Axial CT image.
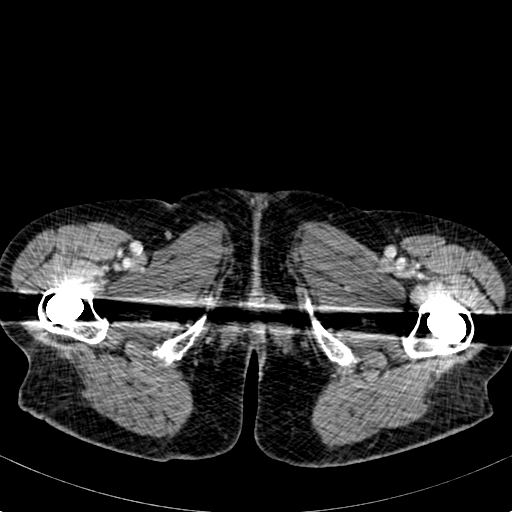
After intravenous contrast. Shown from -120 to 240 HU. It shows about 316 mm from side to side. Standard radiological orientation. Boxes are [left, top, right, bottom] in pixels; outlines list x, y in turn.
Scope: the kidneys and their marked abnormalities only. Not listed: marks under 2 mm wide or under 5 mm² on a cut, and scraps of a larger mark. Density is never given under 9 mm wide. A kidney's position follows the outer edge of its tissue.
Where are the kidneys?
This slice is about 23 cm below the level of the kidneys and shows no kidney.
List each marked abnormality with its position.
None.